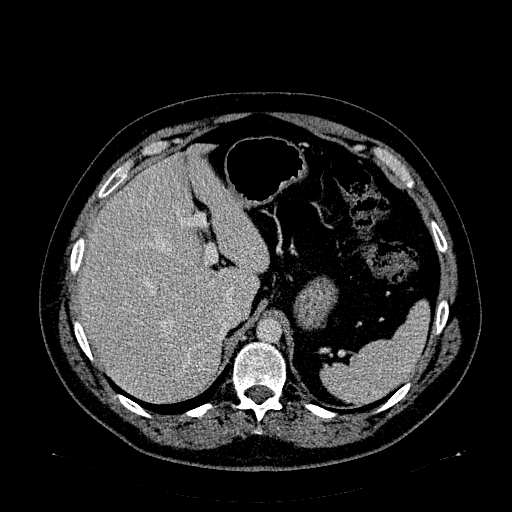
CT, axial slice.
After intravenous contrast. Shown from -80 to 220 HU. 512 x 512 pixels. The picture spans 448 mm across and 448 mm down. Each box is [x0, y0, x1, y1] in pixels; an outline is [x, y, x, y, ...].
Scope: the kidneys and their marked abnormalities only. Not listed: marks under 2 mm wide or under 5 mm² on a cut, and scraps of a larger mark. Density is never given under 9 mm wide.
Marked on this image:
No kidney is on this slice, which lies less than 3 cm above the level of the kidneys.